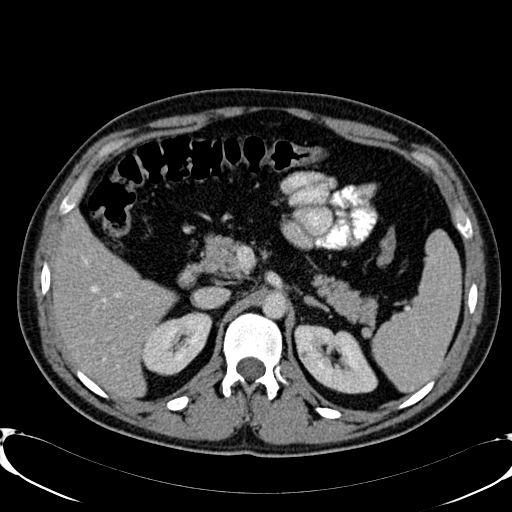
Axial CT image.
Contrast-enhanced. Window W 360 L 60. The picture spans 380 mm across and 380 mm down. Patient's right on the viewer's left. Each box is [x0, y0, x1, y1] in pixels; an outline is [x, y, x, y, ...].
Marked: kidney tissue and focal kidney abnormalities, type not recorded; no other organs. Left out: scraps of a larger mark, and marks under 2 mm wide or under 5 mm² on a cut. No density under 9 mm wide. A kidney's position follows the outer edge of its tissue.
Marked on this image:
Right kidney tissue: [142, 311, 213, 377], at the level of its upper pole. Left kidney tissue: [293, 324, 377, 396].
5 mm abnormality of the left kidney, medial part, at [300, 351, 308, 358].
No focal abnormality is marked in the right kidney on this image.